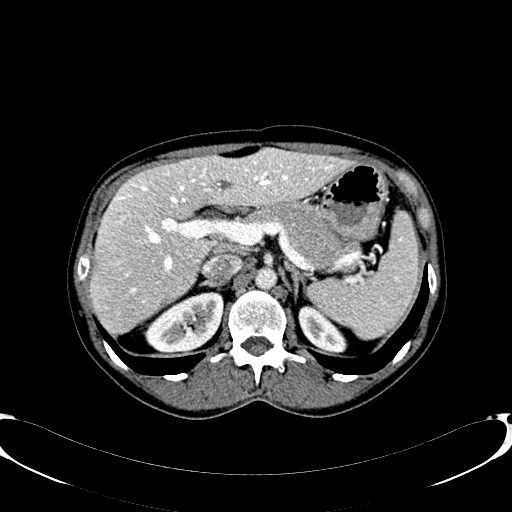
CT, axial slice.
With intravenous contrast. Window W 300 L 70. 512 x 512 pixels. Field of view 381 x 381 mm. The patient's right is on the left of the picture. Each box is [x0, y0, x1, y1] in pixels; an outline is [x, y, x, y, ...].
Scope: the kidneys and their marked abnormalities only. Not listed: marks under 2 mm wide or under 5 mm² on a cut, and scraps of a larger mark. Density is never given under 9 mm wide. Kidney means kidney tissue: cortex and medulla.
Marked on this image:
Right kidney [144, 291, 226, 355]; the slice crosses its upper pole. Left kidney [297, 304, 349, 355], at the level of its upper pole.
No lesion is recorded in either kidney on this cut.